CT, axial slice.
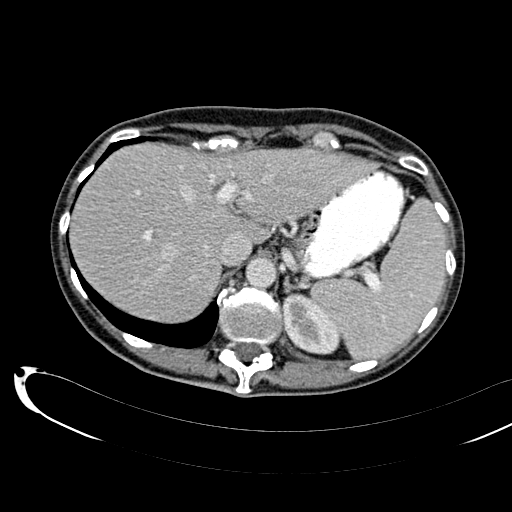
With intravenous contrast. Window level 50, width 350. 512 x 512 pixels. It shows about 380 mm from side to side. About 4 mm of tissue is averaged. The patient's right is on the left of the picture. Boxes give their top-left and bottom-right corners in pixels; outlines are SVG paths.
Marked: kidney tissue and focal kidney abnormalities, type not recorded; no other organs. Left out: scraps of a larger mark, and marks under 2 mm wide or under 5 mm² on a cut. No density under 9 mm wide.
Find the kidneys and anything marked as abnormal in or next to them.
The right kidney is not seen on this cut. Left kidney tissue: outline M291 295L305 296L312 303L319 306L329 316L335 329L337 330L338 336L340 337V342L338 343L337 348L333 352L326 354L311 353L307 352L306 350L298 348L294 344L292 339L285 331L283 316L284 300Z, cut through its upper pole.
No focal abnormality is marked in the left kidney on this image.